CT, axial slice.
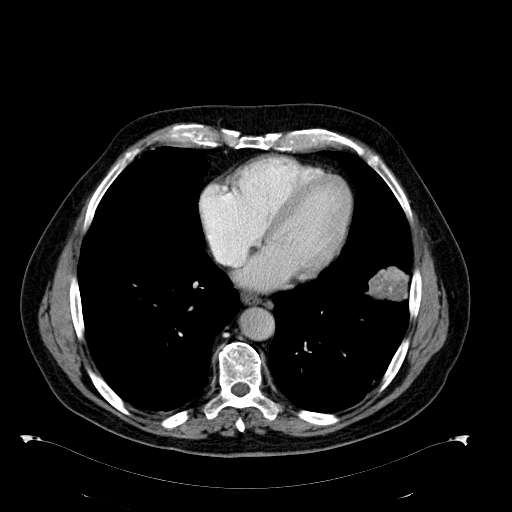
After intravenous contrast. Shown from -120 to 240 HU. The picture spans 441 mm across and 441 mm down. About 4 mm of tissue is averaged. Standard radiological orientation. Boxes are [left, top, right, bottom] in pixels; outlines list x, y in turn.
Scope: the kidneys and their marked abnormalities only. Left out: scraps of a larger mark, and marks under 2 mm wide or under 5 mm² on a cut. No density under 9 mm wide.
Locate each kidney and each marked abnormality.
No kidney is on this slice, which lies roughly 6 cm above the level of the kidneys.